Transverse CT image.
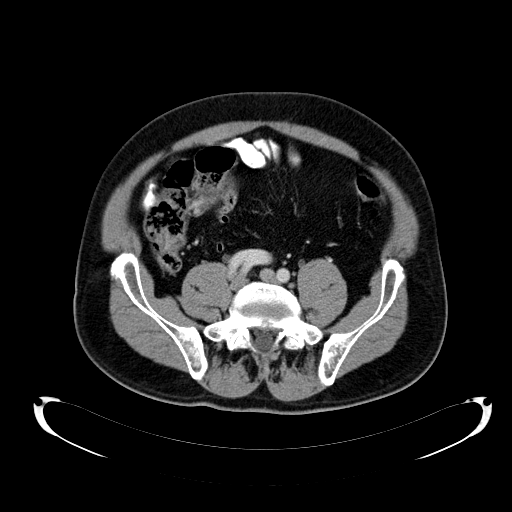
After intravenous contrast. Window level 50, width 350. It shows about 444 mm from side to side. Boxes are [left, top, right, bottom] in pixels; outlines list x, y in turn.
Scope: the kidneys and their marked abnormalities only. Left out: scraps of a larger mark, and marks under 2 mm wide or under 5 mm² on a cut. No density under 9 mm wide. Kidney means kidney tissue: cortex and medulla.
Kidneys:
This slice is about 5 cm below the level of the kidneys and shows no kidney.